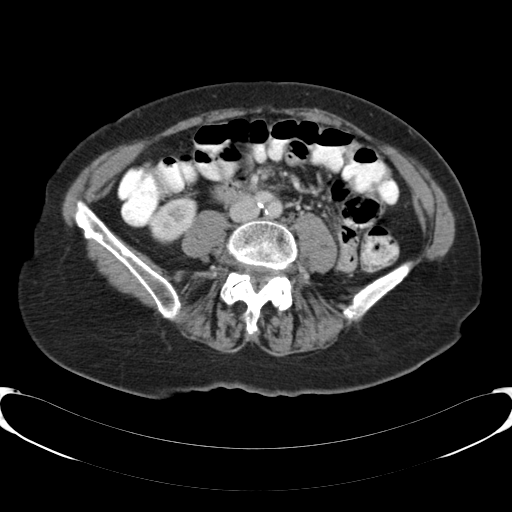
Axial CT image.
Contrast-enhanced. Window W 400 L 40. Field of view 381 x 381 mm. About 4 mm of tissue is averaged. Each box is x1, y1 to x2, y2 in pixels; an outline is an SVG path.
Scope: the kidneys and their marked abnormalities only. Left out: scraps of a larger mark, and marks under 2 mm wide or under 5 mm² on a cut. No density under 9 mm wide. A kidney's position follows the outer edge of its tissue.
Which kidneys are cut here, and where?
The right renal parenchyma is at x1=149 y1=197 x2=198 y2=244, at the level of its lower third. The left kidney is not seen on this cut.
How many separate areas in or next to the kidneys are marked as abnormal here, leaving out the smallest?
None.
No focal abnormality is marked in the right kidney on this image.